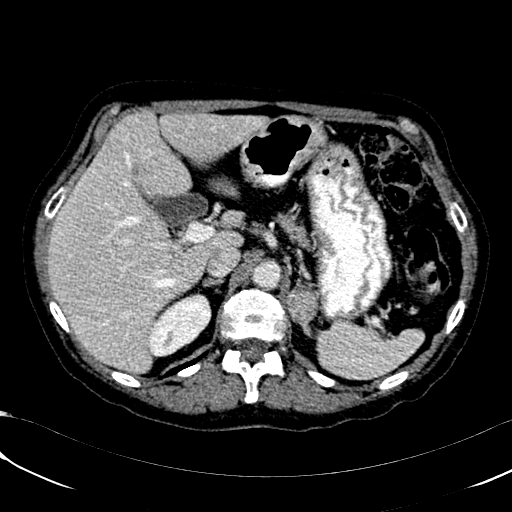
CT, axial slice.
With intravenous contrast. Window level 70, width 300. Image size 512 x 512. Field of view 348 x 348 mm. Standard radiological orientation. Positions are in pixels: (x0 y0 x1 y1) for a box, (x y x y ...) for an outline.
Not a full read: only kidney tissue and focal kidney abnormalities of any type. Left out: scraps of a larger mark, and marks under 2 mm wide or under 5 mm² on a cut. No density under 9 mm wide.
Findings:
Right kidney (147 293 213 358), at the level of its upper third. The left kidney is not seen on this cut.
No focal abnormality is marked in the right kidney on this image.